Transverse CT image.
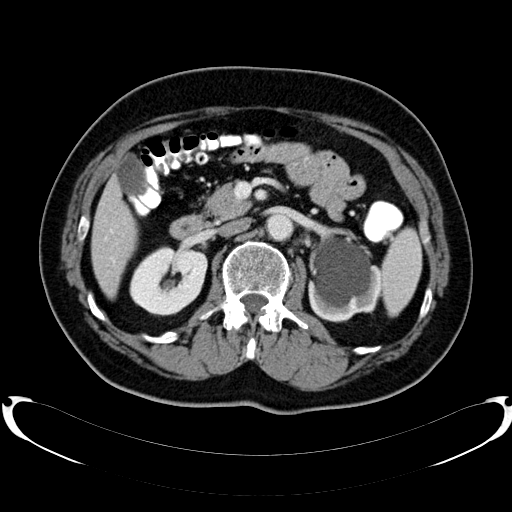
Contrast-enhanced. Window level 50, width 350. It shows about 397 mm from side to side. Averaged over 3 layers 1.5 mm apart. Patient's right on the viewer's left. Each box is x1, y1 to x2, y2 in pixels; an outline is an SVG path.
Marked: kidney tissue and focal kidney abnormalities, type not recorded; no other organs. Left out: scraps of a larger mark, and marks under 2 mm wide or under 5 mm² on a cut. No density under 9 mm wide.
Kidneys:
Right kidney x1=128 y1=246 x2=210 y2=318. Left kidney x1=306 y1=264 x2=382 y2=323.
No lesion is recorded in either kidney on this cut.